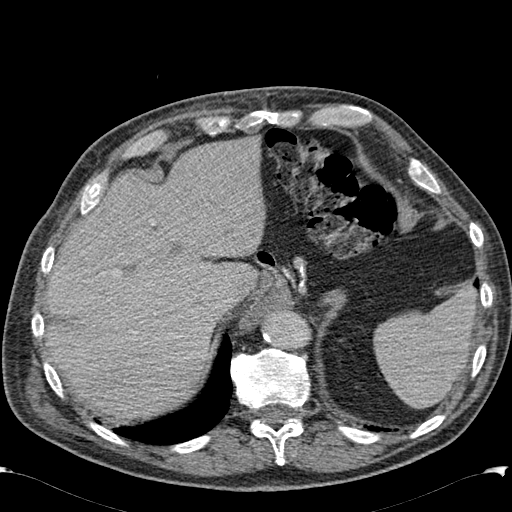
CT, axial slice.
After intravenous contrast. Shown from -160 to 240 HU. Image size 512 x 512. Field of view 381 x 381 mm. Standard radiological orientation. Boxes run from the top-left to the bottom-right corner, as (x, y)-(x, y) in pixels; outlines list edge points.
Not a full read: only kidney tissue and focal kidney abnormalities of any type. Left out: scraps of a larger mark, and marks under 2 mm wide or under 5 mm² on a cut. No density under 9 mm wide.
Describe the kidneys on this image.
This slice is less than 3 cm above the level of the kidneys and shows no kidney.